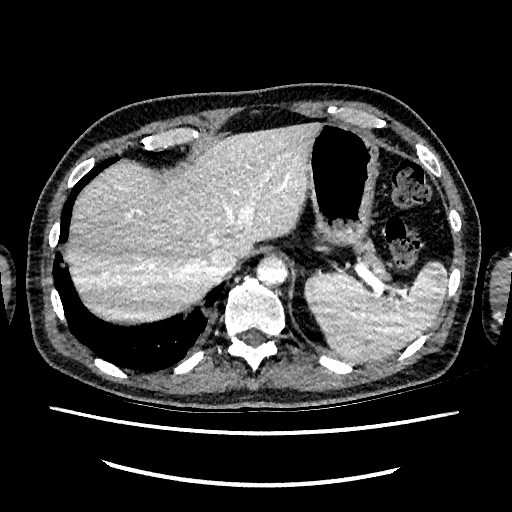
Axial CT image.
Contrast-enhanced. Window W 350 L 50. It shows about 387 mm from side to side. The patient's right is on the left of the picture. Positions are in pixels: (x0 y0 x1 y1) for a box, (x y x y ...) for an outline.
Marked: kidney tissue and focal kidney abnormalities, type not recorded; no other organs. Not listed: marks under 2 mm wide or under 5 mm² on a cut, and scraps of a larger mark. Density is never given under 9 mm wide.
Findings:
The slice lies above the level of the kidney, by roughly 3 cm; no kidney tissue is cut.